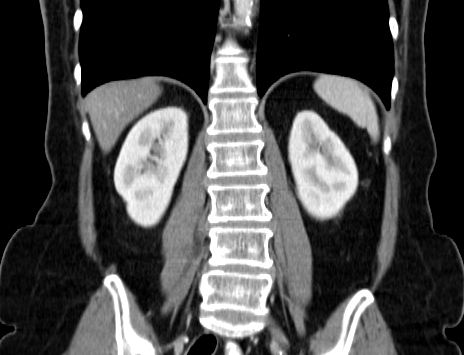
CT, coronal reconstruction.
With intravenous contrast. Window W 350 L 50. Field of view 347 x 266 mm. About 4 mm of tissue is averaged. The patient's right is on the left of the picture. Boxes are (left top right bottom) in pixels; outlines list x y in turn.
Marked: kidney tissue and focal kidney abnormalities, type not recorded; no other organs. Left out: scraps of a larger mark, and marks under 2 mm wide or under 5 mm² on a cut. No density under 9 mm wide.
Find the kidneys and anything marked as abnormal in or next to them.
Right kidney tissue: outline (167 106 179 106 184 109 188 120 189 148 186 159 173 189 171 199 163 216 154 226 146 227 135 223 130 217 127 210 126 202 116 190 114 182 114 170 124 140 129 131 139 120 149 112 152 112 158 108 165 108). Left kidney tissue: outline (303 110 312 110 316 112 346 145 355 162 358 173 358 186 356 192 338 213 327 219 319 219 314 217 309 214 302 205 297 193 296 181 289 160 289 144 292 127 297 113).
No focal abnormality is recorded in either kidney on this cut.